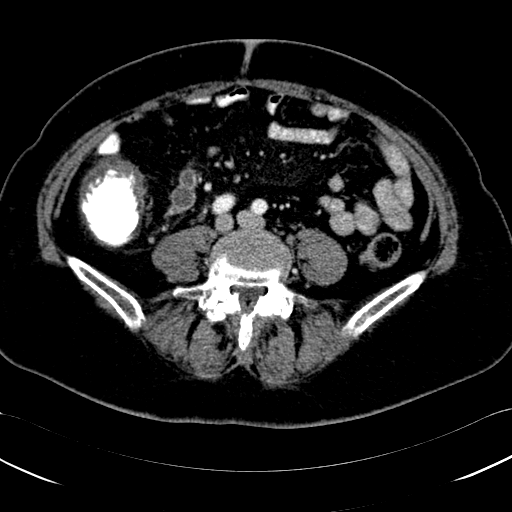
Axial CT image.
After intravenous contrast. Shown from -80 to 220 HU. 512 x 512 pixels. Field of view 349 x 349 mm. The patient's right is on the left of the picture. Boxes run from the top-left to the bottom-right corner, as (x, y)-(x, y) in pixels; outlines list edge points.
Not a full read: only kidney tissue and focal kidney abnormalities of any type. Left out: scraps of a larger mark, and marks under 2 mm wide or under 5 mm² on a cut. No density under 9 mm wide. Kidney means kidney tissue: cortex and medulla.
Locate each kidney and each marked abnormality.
The slice lies below the level of the kidneys, by less than 3 cm; no kidney tissue is cut.